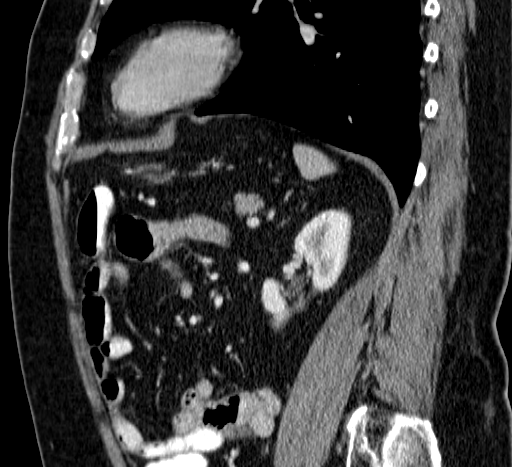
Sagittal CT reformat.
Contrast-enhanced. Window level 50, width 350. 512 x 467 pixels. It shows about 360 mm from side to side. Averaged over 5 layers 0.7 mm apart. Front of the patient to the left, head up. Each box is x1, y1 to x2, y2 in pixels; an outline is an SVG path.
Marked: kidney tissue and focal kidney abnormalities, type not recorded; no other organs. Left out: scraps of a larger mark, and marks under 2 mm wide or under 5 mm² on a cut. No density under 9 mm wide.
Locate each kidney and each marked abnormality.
Left kidney tissue: in two parts, outline M268 279H272L279 284L282 295L286 302L287 308L289 311L287 313V318L283 322H275L273 315L267 311L264 306L262 299V291L264 283Z and outline M328 209L343 210L348 215L350 219V234L348 238L345 263L337 281L328 289L320 291L314 290L313 272L311 267L302 256H296L294 243L297 235L306 225L307 222L319 213Z.
No focal lesion is recorded in the left kidney on this cut.